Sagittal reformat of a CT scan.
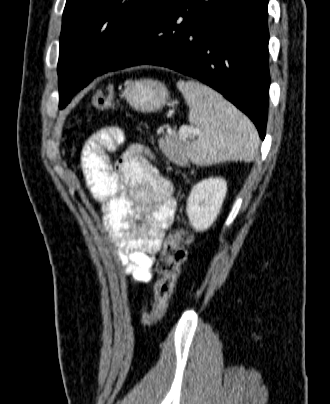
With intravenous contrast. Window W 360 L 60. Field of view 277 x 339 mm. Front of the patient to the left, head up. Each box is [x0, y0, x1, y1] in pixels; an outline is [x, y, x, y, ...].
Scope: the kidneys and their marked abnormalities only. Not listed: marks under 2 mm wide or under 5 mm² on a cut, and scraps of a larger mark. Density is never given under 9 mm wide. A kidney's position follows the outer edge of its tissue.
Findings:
Left kidney tissue: [185, 177, 228, 232].
The left kidney shows no marked abnormality here.